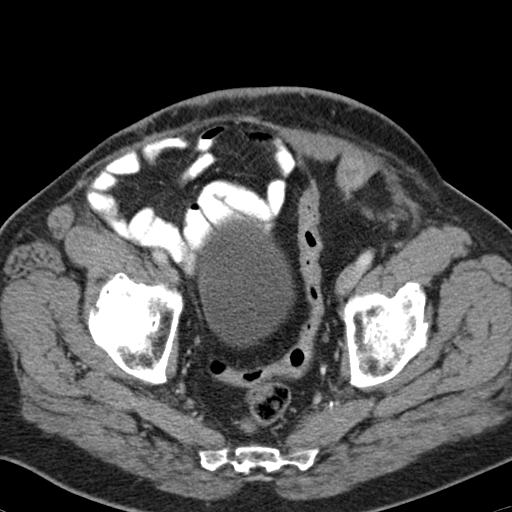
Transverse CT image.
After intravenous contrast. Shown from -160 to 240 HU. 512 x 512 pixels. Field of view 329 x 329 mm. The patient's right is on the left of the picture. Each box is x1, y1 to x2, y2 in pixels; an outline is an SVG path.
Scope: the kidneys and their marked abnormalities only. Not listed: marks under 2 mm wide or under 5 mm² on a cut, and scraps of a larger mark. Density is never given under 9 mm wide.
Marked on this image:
This slice is roughly 12 cm below the level of the kidneys and shows no kidney.